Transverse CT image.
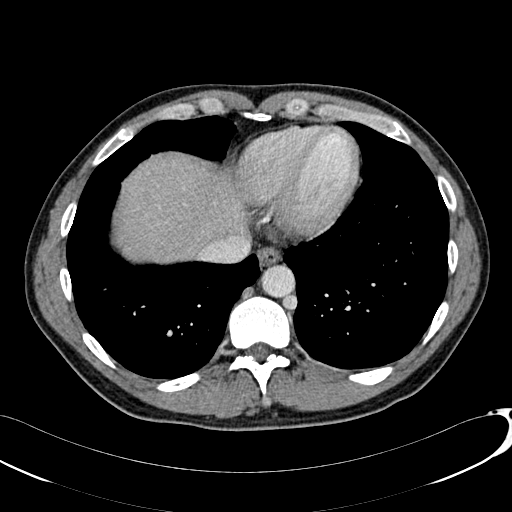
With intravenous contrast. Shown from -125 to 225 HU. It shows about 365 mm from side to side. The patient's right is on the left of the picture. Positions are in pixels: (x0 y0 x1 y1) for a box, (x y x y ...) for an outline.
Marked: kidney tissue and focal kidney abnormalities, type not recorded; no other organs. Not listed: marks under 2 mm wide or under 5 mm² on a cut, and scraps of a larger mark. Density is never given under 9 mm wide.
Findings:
No kidney is on this slice, which lies about 6 cm above the level of the kidneys.